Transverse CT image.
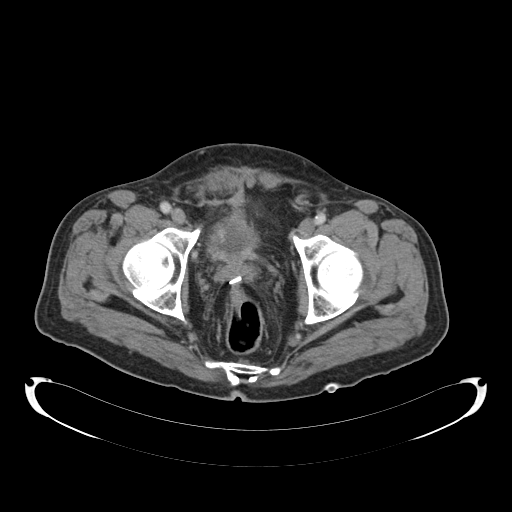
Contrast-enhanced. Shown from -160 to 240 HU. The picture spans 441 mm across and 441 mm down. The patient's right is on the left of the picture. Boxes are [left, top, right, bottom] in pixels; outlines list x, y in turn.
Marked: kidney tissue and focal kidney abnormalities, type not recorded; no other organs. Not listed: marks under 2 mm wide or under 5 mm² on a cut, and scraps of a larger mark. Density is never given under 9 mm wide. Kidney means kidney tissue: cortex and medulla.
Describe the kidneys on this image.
The slice lies below the level of the kidneys, by about 11 cm; no kidney tissue is cut.